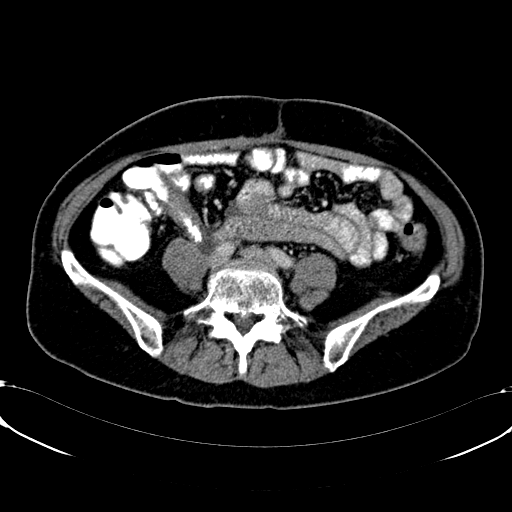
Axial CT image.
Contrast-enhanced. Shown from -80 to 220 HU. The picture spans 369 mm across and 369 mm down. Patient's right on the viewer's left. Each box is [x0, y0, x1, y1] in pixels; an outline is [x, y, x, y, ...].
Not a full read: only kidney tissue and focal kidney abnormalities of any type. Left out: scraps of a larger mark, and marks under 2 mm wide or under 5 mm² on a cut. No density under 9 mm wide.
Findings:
This slice is roughly 5 cm below the level of the kidneys and shows no kidney.